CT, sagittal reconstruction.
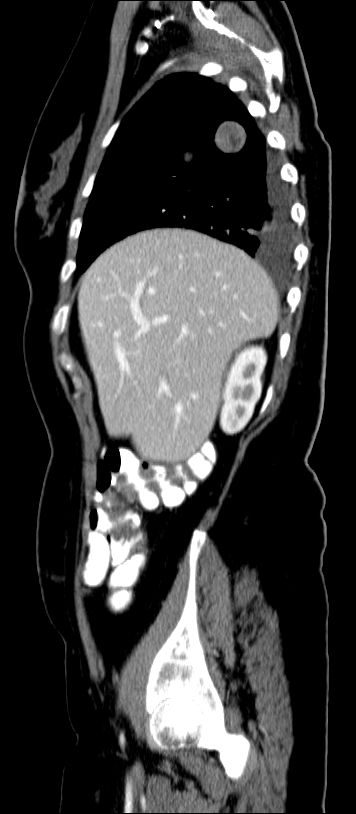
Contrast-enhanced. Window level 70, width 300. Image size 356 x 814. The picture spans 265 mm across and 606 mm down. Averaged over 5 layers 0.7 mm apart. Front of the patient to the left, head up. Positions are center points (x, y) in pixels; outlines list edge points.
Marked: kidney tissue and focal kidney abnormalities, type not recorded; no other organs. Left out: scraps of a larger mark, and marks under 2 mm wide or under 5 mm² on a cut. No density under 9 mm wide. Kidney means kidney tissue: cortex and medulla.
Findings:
Right kidney tissue: outline (247, 346) (262, 347) (265, 353) (267, 364) (263, 370) (261, 395) (254, 409) (252, 417) (244, 429) (235, 435) (227, 435) (220, 425) (223, 405) (223, 391) (225, 388) (230, 367) (243, 349).
No focal abnormality is marked in the right kidney on this image.